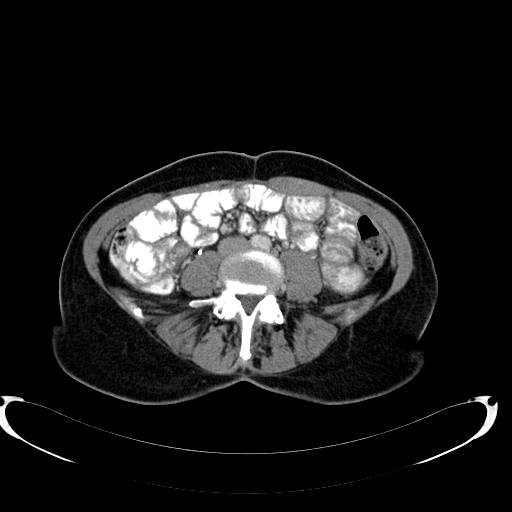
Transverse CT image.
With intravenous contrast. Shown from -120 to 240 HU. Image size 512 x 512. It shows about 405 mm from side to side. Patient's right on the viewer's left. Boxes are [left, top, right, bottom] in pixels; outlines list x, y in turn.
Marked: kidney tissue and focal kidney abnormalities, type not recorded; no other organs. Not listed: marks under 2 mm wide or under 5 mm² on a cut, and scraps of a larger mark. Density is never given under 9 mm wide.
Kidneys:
No kidney is on this slice, which lies about 3 cm below the level of the kidney.